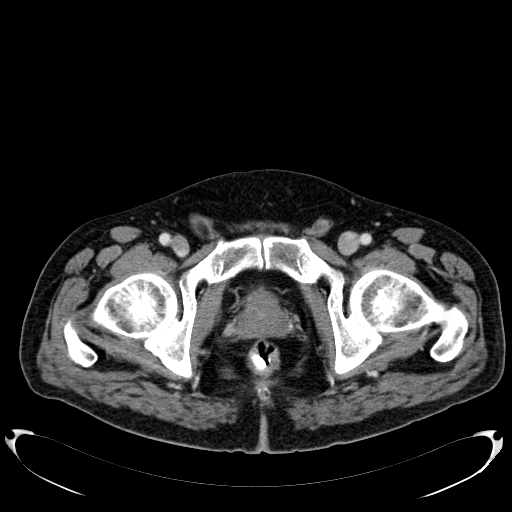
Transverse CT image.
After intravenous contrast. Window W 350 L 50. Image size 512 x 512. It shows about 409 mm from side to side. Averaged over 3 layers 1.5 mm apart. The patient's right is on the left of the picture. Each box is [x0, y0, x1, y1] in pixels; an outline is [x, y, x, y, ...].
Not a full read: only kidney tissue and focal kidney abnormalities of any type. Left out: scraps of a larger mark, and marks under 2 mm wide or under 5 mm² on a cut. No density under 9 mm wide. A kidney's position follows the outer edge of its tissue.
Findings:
No kidney is on this slice, which lies about 20 cm below the level of the kidneys.